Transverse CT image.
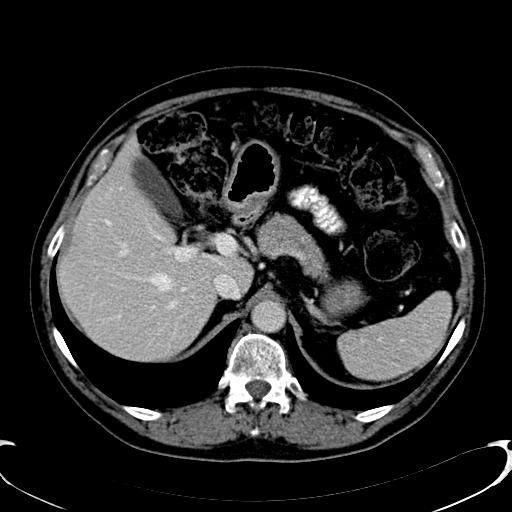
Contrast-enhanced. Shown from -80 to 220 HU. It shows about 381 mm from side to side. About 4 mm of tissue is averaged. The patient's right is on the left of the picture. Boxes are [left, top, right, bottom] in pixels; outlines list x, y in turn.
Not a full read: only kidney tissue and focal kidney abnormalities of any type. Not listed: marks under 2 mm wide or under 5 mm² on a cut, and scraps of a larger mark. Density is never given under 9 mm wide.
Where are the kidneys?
This slice is less than 3 cm above the level of the kidneys and shows no kidney.
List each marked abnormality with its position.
None.